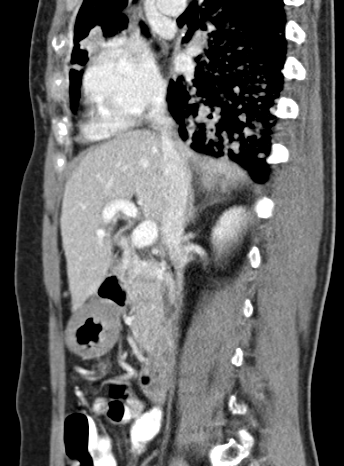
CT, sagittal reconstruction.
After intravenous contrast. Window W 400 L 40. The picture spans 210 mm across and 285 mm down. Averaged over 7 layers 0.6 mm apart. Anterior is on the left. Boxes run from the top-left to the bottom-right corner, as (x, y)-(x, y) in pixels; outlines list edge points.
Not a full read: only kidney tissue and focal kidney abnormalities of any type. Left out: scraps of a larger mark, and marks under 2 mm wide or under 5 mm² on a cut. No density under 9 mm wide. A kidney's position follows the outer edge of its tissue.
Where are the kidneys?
Right kidney (211, 207)-(248, 255).
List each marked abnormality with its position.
No focal abnormality is marked in the right kidney on this image.